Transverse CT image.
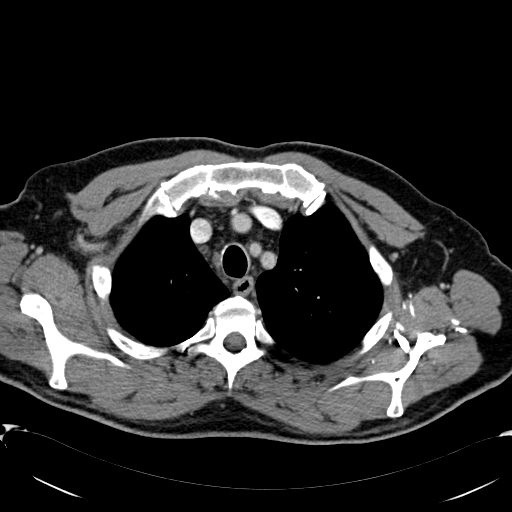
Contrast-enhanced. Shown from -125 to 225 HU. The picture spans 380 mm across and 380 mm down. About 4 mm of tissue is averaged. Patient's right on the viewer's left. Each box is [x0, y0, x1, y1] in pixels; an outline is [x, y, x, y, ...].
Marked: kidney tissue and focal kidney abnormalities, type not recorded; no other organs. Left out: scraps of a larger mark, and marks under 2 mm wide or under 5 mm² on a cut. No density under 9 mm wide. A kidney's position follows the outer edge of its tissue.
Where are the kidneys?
The slice lies above the level of the kidney, by roughly 25 cm; no kidney tissue is cut.
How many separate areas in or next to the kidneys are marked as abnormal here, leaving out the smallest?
None.